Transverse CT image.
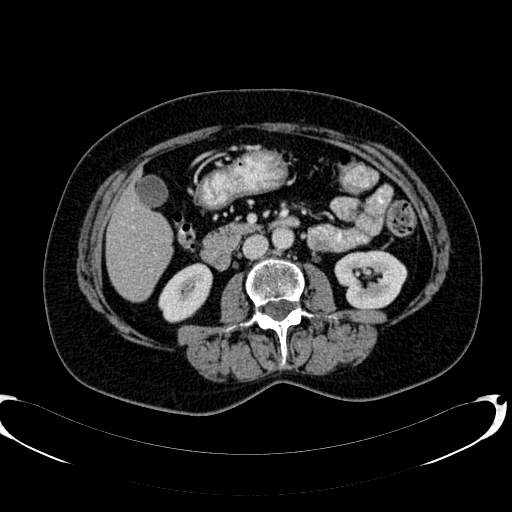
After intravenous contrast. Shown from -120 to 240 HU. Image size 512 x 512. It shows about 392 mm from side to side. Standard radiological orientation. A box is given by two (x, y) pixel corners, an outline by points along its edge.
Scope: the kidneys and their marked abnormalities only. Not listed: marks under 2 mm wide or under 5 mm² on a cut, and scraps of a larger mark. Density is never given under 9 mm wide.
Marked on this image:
Right kidney tissue: (157, 262)-(214, 325), cut through its lower pole. Left kidney tissue: (334, 249)-(410, 312).
No focal abnormality is marked in either kidney on this image.